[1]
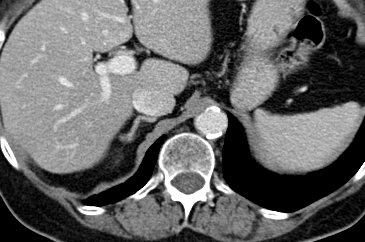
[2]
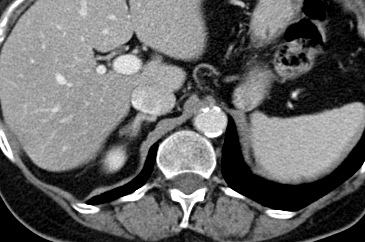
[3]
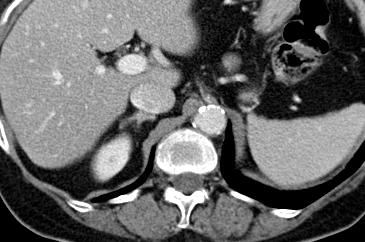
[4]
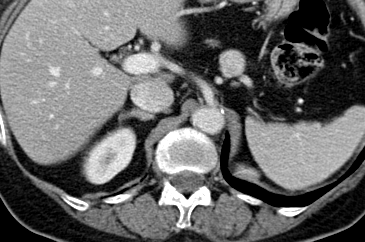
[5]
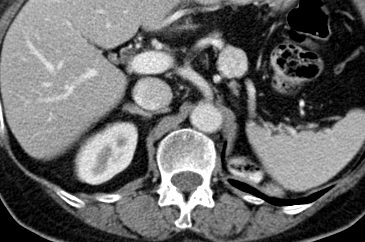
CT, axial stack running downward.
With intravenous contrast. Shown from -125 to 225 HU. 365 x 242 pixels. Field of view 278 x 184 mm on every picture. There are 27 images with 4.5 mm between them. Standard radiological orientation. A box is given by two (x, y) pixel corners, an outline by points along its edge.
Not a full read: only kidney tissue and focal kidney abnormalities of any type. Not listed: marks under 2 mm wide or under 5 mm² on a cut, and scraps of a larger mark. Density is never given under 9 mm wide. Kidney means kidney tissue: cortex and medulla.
Right kidney: first seen on image 2. On image 4, right kidney (83, 128)-(137, 187). No abnormality is marked on images 1 to 5.
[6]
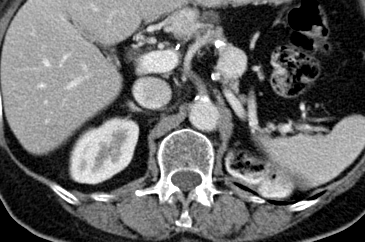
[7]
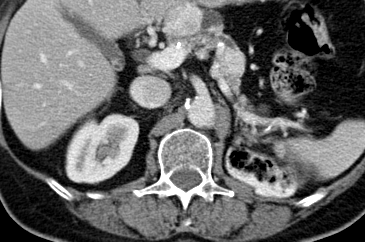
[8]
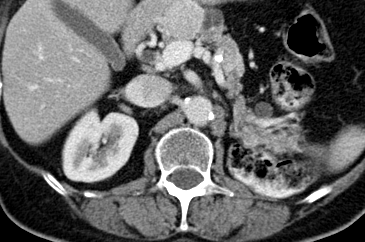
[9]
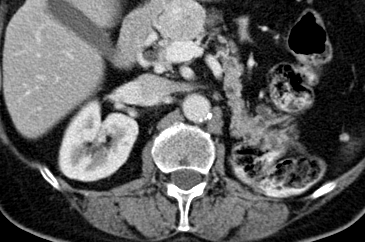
Image 8: right kidney (61, 107)-(141, 183).
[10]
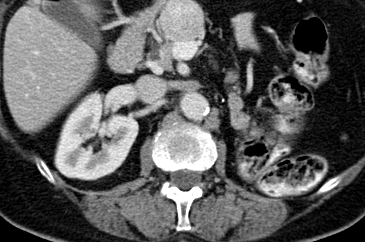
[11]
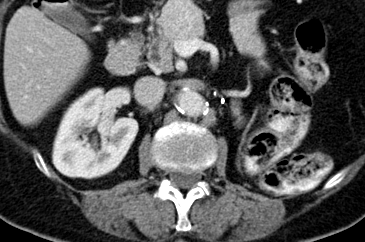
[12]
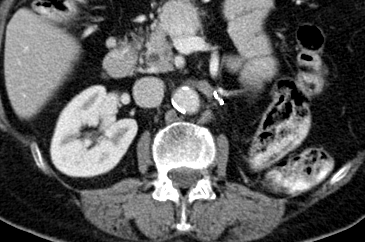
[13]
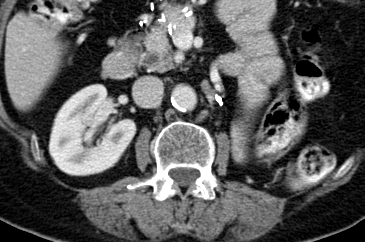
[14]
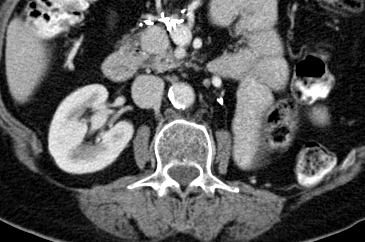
Image 14: right kidney (46, 82)-(135, 175).
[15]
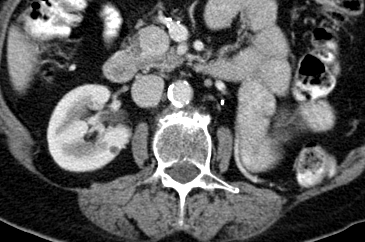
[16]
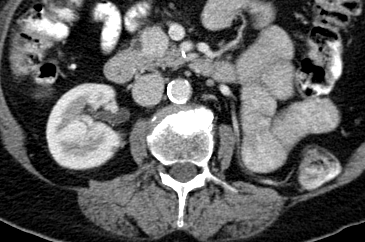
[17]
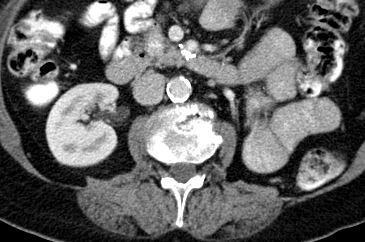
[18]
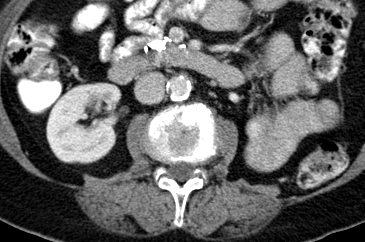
On image 15, right kidney (46, 82)-(133, 174). Abnormality of the right kidney, posteromedial mid portion, 0.6 x 0.6 cm, seen from image 15 to 16; on image 15 it is at (109, 145)-(119, 154).
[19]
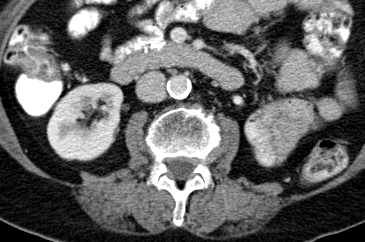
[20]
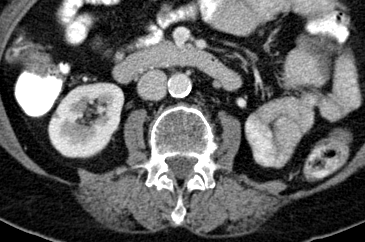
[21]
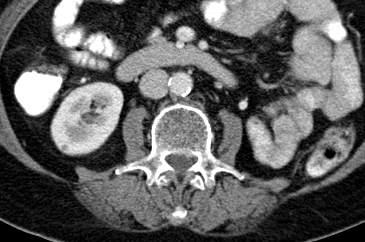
Image 20: right kidney (47, 81)-(126, 160). 0.6 x 0.6 cm abnormality of the right kidney, lateral lower pole, seen on image 20, (50, 110)-(60, 119). Another abnormality on the right continues beyond image 21.
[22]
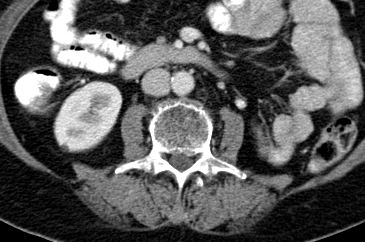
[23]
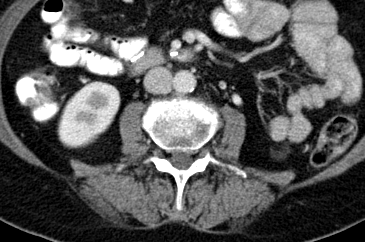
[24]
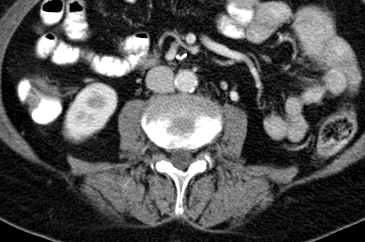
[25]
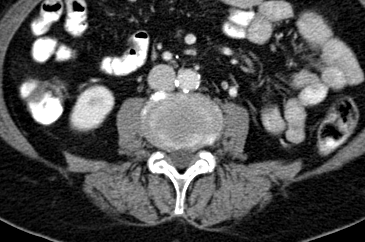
On image 24, right kidney (63, 82)-(118, 143). 0.7 x 0.6 cm abnormality of the right kidney, posterolateral lower pole, on images 21 to 22, widest on image 22 at (59, 142)-(70, 154).
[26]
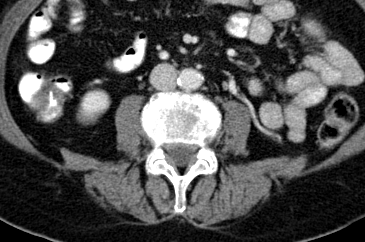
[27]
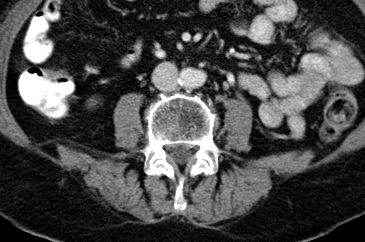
Images 26 to 27: no abnormality recorded. The right kidney ends on image 26.
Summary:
Right kidney: about 12.5 cm long, about 210 mL of kidney tissue, three marked abnormalities seen on these images.
There is no left kidney.